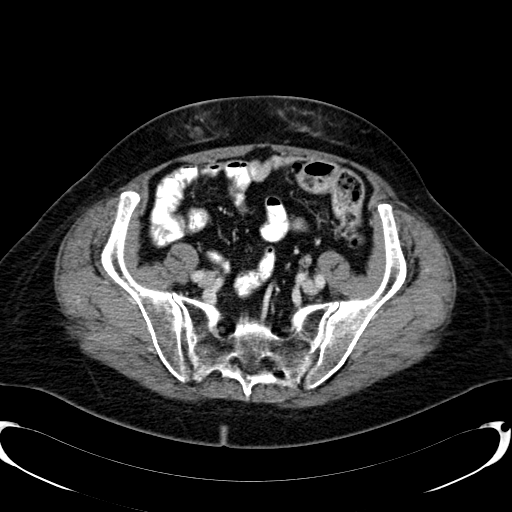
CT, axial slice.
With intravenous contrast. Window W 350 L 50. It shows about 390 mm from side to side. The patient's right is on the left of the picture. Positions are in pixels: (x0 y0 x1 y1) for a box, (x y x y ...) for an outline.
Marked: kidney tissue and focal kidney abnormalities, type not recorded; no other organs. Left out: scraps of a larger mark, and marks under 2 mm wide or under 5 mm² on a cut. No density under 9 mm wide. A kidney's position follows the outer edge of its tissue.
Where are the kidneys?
This slice is about 8 cm below the level of the kidney and shows no kidney.
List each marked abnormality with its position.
None.